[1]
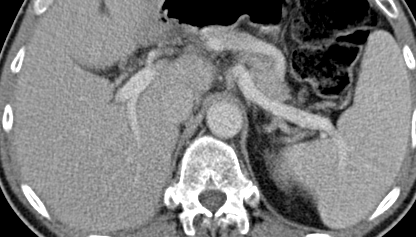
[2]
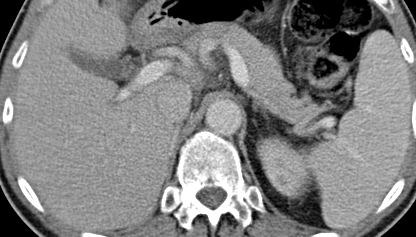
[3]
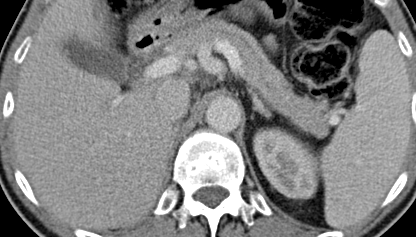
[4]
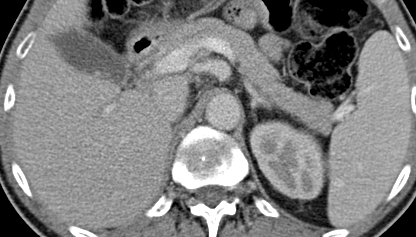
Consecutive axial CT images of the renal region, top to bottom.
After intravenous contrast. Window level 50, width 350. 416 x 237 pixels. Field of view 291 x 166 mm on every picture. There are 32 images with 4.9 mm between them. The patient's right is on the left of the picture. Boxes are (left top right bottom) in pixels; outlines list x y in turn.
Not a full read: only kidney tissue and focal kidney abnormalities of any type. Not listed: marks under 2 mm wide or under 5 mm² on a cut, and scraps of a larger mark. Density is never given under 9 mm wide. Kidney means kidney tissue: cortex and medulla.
Left kidney: first seen on image 1. On image 4, left kidney (248 119 326 202). Images 1 to 4: no focal abnormality recorded.
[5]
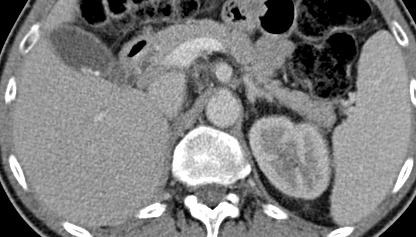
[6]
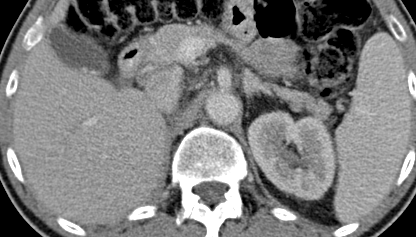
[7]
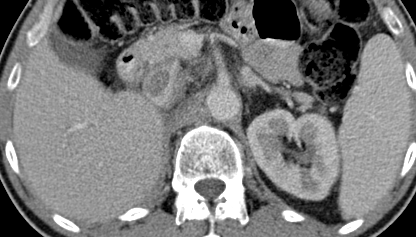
Image 7: left kidney (245 106 340 203). No focal abnormality is marked on images 5 to 7.
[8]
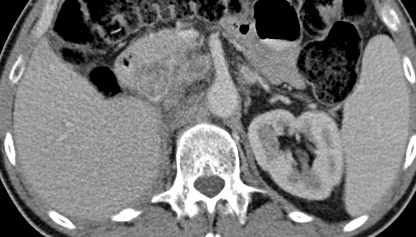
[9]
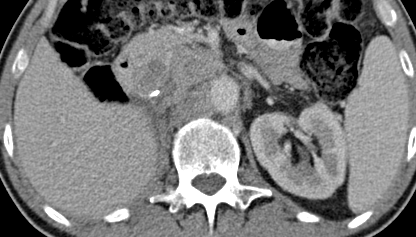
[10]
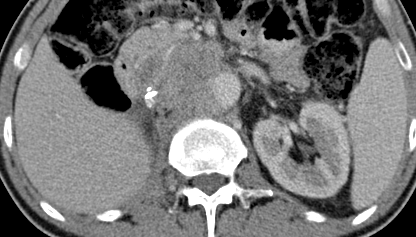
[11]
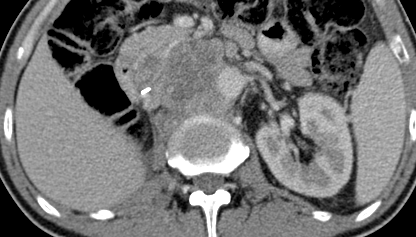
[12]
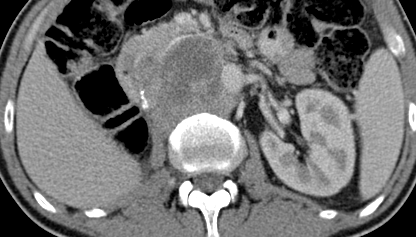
Image 8: left kidney (246 108 346 202). No focal abnormality is marked on images 8 to 12.
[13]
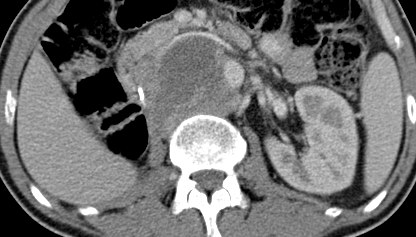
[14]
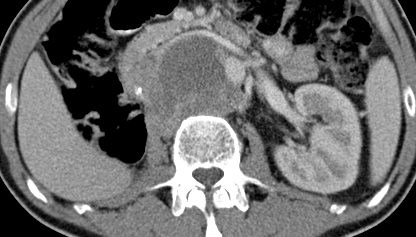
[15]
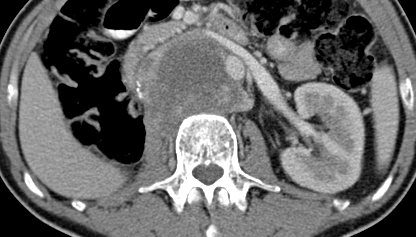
On image 14, left kidney (272 82 363 196). Images 13 to 15: no focal abnormality recorded.
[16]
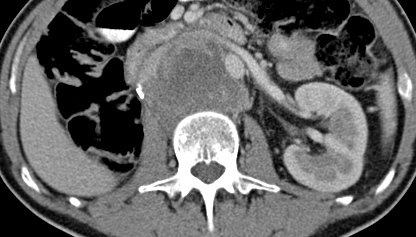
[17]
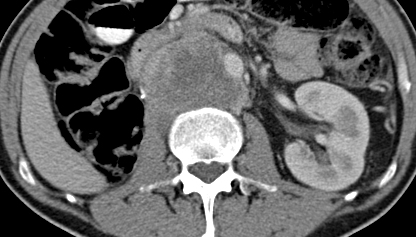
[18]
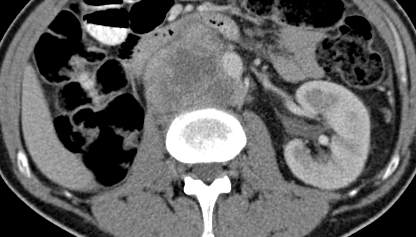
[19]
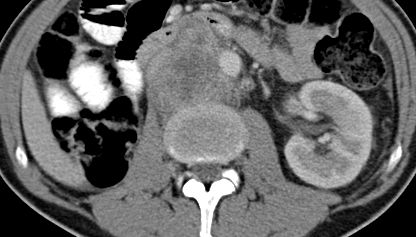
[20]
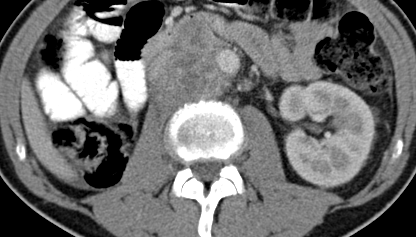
Image 16: left kidney (282 80 370 195). No focal abnormality is marked on images 16 to 20.
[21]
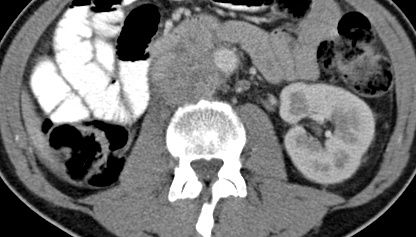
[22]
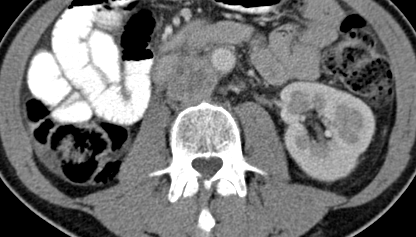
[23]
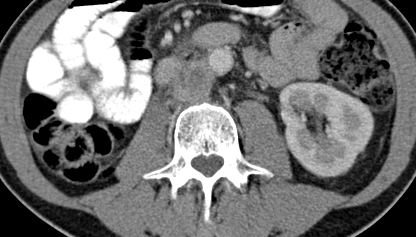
On image 23, left kidney (278 80 376 179). No focal abnormality is marked on images 21 to 23.
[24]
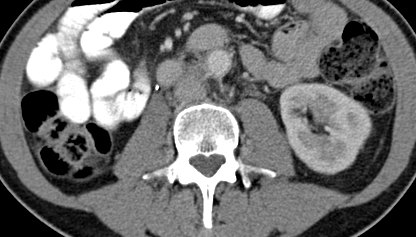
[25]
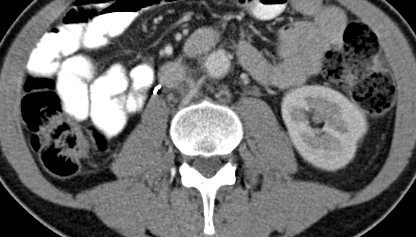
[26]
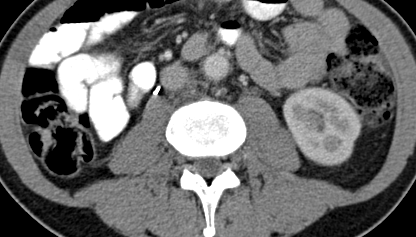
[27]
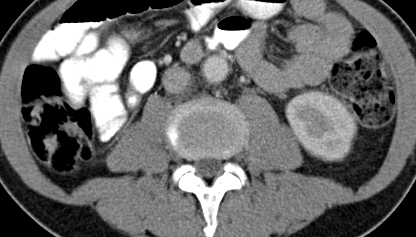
Image 24: left kidney (278 82 373 176). Images 24 to 27: no focal abnormality recorded.
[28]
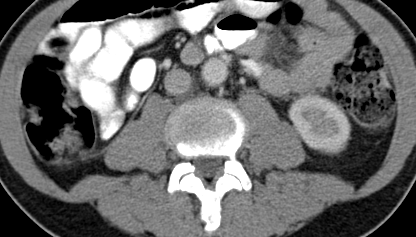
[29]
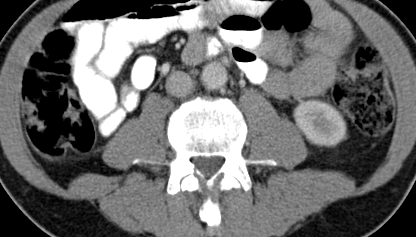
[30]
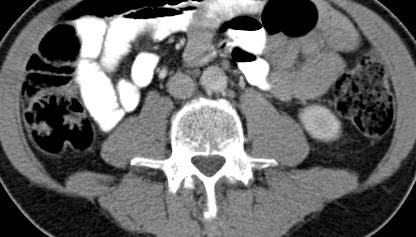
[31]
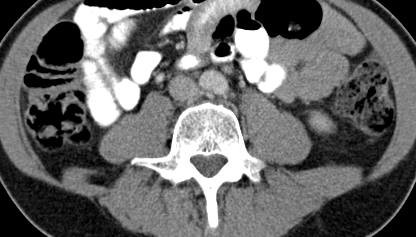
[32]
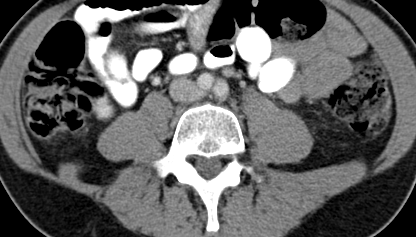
On image 31, left kidney (308 109 336 136). Images 28 to 32: no focal abnormality recorded. Left kidney: last seen on image 31.
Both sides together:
The right renal fossa holds no kidney.
Left kidney: about 16 cm long, about 360 mL of kidney tissue, no marked focal abnormalities.